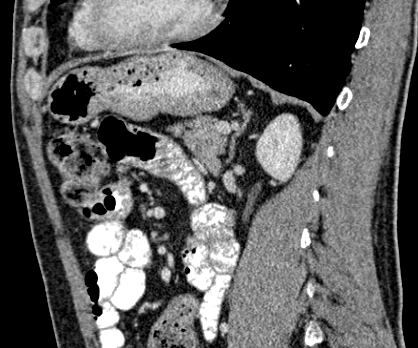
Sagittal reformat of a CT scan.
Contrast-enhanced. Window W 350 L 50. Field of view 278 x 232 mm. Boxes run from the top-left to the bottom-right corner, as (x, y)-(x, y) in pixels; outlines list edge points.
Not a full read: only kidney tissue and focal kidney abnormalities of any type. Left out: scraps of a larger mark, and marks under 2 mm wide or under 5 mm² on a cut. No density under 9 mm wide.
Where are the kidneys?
The left renal parenchyma is at (254, 112)-(304, 180).
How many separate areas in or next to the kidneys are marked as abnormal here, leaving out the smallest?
None.
No focal abnormality is marked in the left kidney on this image.